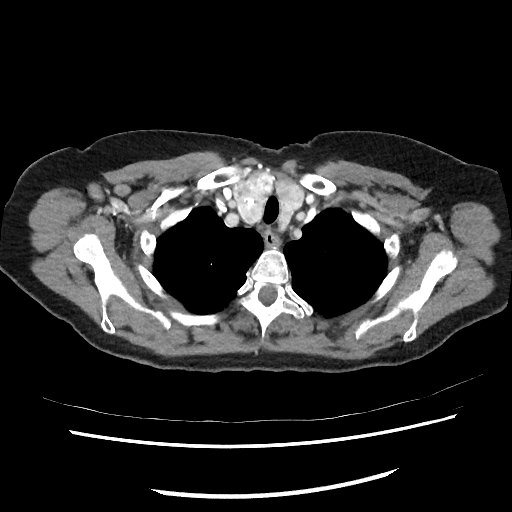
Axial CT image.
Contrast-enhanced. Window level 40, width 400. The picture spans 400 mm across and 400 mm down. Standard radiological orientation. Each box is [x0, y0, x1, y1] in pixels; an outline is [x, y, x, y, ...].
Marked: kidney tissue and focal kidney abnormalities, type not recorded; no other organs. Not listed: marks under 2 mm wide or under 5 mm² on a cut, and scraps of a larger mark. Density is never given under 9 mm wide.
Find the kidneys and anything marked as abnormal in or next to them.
No kidney is on this slice, which lies roughly 21 cm above the level of the kidneys.